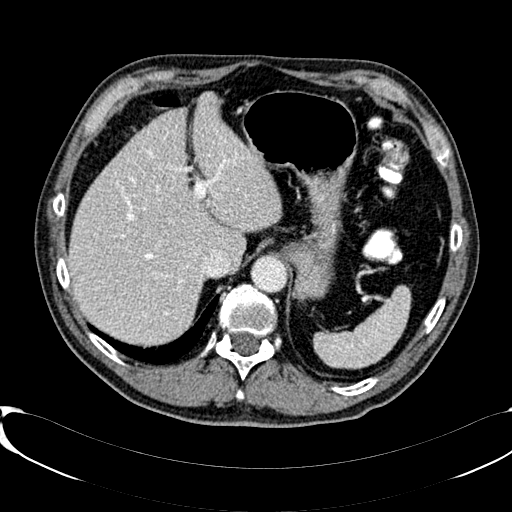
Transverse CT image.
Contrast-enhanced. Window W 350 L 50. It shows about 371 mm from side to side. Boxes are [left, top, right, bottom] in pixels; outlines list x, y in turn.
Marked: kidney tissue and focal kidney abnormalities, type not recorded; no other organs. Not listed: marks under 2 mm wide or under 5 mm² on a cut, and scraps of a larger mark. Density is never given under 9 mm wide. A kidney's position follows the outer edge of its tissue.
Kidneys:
No kidney is on this slice, which lies about 3 cm above the level of the kidneys.